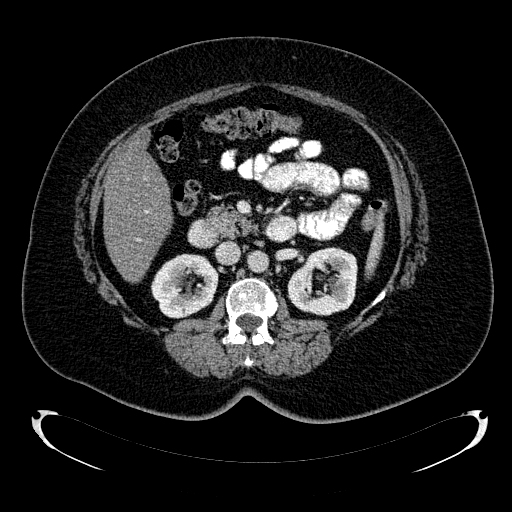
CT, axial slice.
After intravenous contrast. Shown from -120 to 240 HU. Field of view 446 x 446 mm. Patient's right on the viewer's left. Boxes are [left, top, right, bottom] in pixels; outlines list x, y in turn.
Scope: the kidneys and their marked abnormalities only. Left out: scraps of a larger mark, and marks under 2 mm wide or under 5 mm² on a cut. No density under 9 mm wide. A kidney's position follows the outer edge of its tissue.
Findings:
The right renal parenchyma is at [150, 253, 220, 320]. The left renal parenchyma is at [286, 246, 359, 317].
The right kidney has a focal abnormality of 6 x 4 mm, posterior part, at [181, 307, 187, 316]. Marked area at the sinus of the left kidney, at [316, 271, 328, 283]; seen only at its margin on this cut; possibly part of the collecting system rather than a lesion.